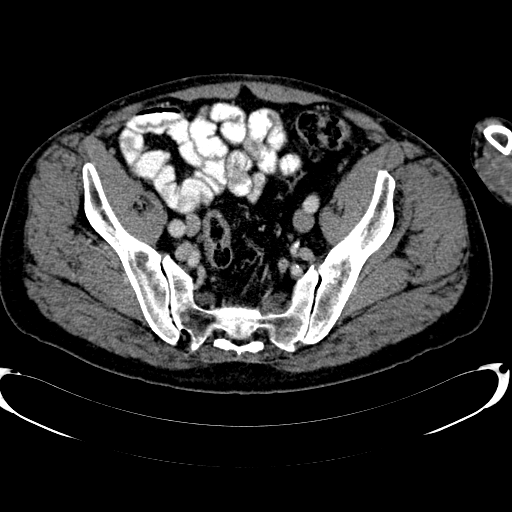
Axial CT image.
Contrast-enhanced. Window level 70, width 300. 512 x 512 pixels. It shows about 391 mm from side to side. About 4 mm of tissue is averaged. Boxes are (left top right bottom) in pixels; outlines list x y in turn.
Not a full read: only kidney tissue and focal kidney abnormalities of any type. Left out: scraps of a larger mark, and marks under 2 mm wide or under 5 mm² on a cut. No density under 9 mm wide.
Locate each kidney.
No kidney is on this slice, which lies about 10 cm below the level of the kidneys.
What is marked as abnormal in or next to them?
None.